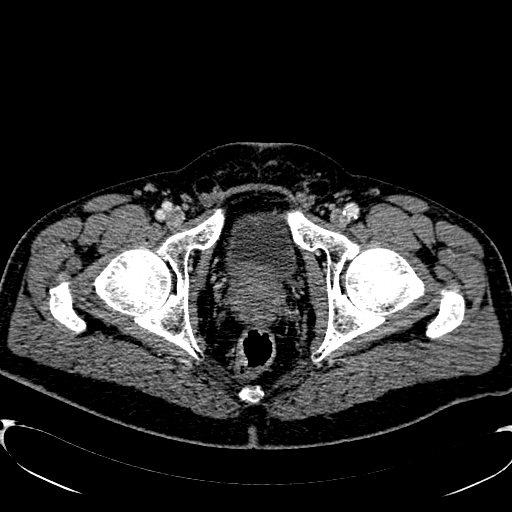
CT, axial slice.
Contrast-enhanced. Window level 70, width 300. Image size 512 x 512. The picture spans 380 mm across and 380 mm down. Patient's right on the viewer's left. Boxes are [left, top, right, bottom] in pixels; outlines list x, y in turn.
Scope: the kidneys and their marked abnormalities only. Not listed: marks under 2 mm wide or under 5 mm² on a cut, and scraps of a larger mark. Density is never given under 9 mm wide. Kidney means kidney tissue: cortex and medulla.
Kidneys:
No kidney is on this slice, which lies roughly 19 cm below the level of the kidney.